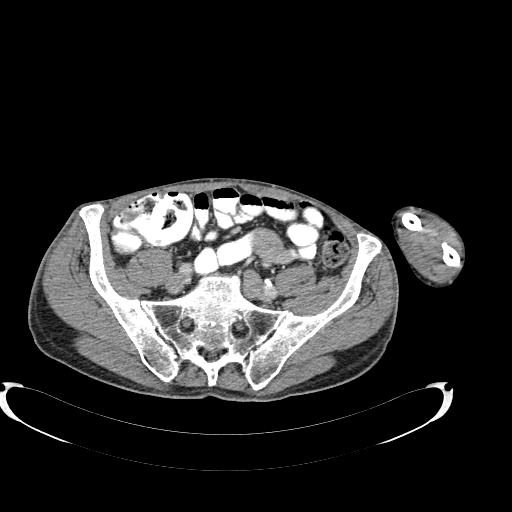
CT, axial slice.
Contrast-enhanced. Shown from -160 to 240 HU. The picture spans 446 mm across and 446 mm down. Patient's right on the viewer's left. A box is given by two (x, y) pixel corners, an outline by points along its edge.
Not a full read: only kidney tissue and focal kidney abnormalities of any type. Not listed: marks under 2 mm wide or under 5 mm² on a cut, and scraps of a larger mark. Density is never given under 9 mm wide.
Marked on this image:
This slice is roughly 7 cm below the level of the kidneys and shows no kidney.